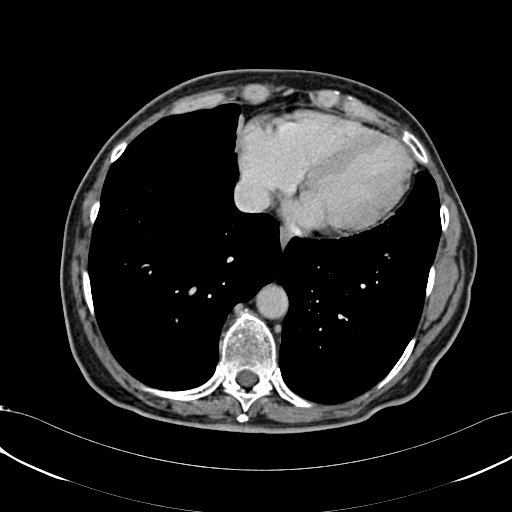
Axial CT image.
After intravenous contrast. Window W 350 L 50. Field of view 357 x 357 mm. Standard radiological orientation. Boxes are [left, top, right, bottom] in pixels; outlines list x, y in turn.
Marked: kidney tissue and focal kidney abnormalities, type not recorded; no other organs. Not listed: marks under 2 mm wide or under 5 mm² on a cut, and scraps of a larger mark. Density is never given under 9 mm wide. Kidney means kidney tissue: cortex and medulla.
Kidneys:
The slice lies above the level of the kidneys, by roughly 10 cm; no kidney tissue is cut.